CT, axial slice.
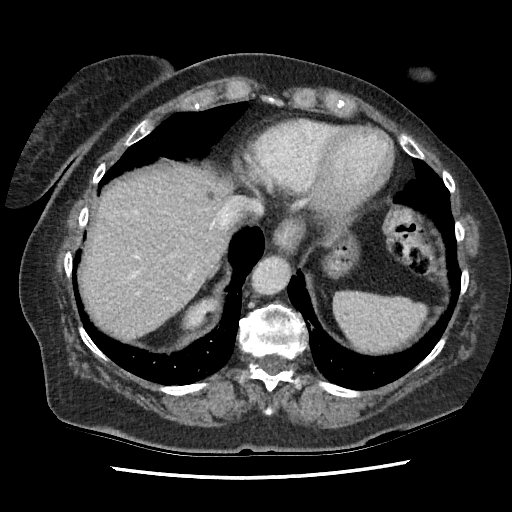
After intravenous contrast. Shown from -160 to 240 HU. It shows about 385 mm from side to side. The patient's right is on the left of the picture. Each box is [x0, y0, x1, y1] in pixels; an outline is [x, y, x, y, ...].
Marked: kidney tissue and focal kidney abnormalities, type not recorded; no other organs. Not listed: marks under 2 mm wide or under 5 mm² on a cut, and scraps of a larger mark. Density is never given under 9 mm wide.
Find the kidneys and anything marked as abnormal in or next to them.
Right kidney tissue: [181, 297, 219, 331]; the slice crosses its upper pole. No left kidney on this image.
The right kidney shows no marked focal lesion here.